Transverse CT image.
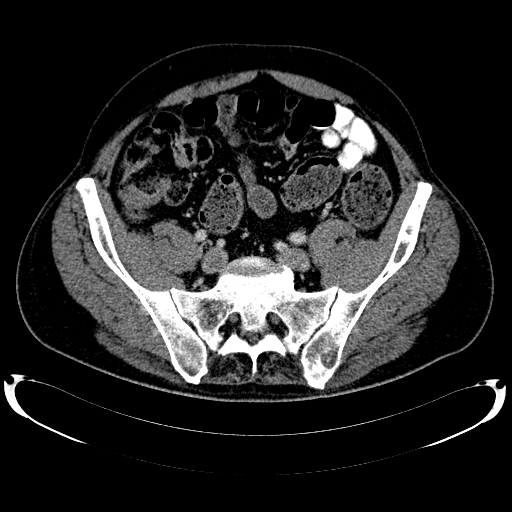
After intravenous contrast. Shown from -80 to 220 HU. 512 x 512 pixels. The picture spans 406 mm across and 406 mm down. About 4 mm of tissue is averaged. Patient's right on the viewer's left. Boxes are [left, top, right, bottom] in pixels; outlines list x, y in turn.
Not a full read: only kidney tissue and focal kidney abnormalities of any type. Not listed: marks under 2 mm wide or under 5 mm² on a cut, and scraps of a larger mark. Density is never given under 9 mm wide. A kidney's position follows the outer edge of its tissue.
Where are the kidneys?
No kidney is on this slice, which lies about 8 cm below the level of the kidneys.
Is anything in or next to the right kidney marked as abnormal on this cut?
No.
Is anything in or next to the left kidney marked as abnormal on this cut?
No.